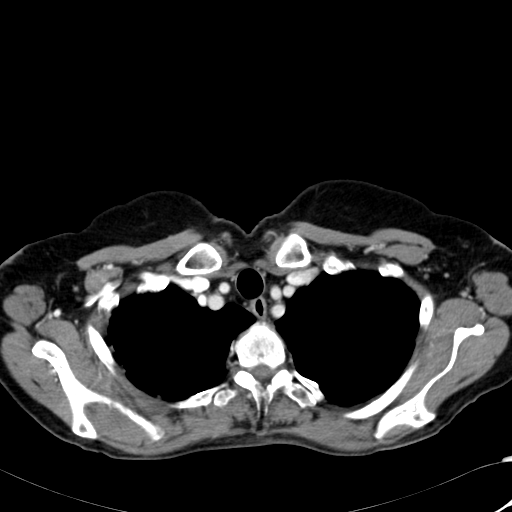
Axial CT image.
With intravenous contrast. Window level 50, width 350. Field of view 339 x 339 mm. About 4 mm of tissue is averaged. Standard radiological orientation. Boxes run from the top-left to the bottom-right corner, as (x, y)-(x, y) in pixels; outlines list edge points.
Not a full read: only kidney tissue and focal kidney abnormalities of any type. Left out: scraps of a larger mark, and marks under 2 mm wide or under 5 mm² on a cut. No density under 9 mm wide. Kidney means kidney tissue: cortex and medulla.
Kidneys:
This slice is roughly 24 cm above the level of the kidney and shows no kidney.